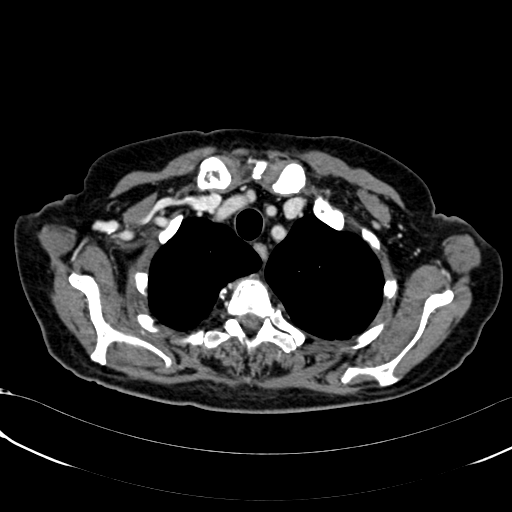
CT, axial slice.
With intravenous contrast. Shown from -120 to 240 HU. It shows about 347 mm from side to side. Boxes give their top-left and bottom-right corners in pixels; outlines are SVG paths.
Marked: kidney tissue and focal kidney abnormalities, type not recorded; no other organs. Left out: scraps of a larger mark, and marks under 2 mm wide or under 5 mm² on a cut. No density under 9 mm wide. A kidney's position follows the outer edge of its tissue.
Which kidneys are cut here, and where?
This slice is roughly 19 cm above the level of the kidneys and shows no kidney.
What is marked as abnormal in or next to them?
None.